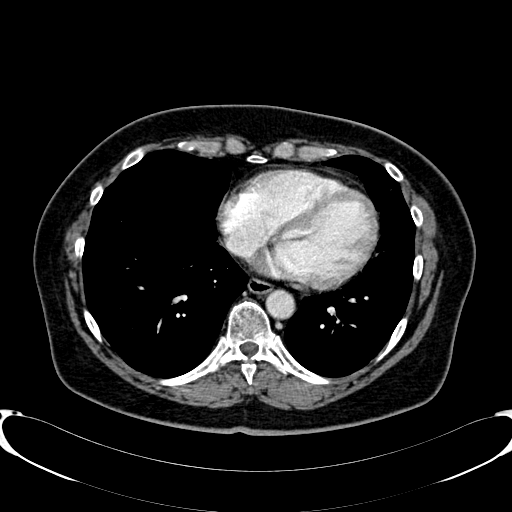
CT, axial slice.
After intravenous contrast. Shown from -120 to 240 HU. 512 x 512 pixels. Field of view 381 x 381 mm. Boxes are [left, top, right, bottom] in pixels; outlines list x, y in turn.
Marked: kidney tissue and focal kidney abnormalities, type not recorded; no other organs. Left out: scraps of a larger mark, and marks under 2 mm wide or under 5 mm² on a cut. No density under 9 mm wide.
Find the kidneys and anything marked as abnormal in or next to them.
The slice lies above the level of the kidneys, by about 9 cm; no kidney tissue is cut.